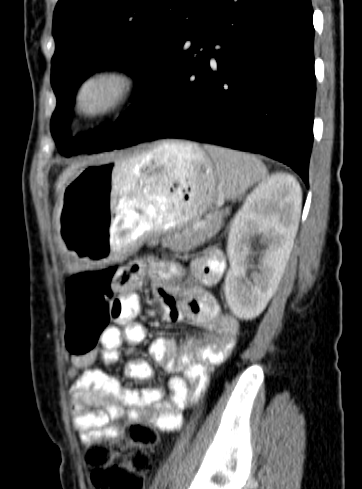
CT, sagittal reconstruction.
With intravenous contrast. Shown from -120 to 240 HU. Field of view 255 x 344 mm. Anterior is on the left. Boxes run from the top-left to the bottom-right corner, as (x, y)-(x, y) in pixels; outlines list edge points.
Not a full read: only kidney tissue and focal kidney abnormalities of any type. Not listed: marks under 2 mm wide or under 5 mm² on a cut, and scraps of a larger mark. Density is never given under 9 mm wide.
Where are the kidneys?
Left kidney tissue: outline (276, 173) (286, 173) (295, 176) (302, 191) (301, 215) (299, 219) (296, 239) (294, 241) (294, 248) (286, 271) (268, 305) (259, 316) (252, 320) (239, 320) (227, 307) (224, 295) (224, 282) (229, 266) (227, 254) (229, 229) (234, 218) (249, 195) (269, 175).
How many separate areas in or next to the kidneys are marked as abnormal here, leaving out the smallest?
None.
No focal lesion is recorded in the left kidney on this cut.